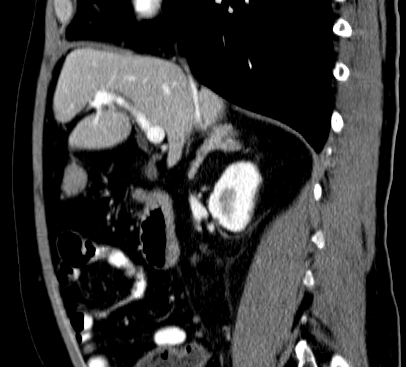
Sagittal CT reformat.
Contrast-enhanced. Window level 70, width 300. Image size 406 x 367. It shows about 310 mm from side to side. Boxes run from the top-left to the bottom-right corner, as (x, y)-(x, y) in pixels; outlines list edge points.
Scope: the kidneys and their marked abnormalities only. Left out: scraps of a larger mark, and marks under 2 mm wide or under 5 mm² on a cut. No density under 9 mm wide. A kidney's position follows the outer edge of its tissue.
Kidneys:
The right renal parenchyma is at (206, 159)-(262, 234).
- Lesion of the right kidney, anterior part, 6 by 4 mm, at (211, 217)-(220, 225).